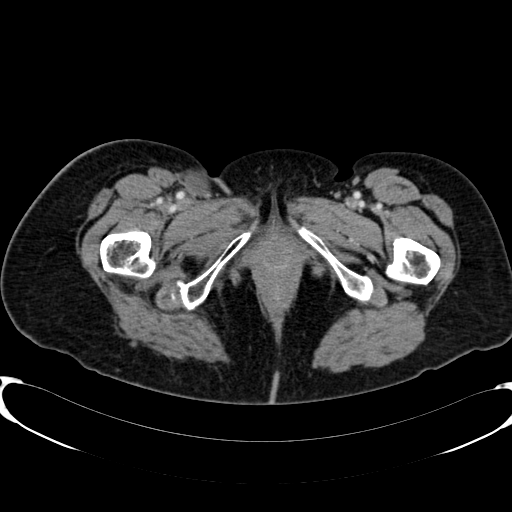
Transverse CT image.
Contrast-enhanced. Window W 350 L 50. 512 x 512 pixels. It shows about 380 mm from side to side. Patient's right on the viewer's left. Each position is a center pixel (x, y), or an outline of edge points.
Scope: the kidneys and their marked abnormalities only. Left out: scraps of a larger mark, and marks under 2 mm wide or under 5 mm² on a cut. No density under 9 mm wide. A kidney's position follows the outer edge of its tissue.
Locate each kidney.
No kidney is on this slice, which lies about 21 cm below the level of the kidneys.
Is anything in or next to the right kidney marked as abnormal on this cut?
No.
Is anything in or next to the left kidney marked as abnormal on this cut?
No.